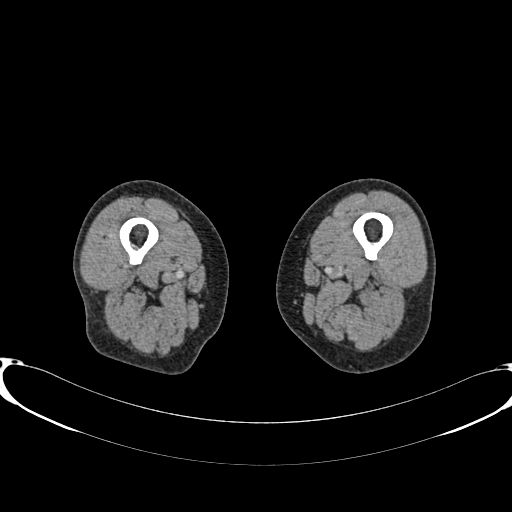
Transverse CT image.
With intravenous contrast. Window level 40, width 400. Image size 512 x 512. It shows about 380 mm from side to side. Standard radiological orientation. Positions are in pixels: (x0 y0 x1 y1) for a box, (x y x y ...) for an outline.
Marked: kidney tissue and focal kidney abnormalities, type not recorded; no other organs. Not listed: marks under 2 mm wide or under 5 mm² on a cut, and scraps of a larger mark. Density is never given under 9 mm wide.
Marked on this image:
This slice is about 40 cm below the level of the kidneys and shows no kidney.